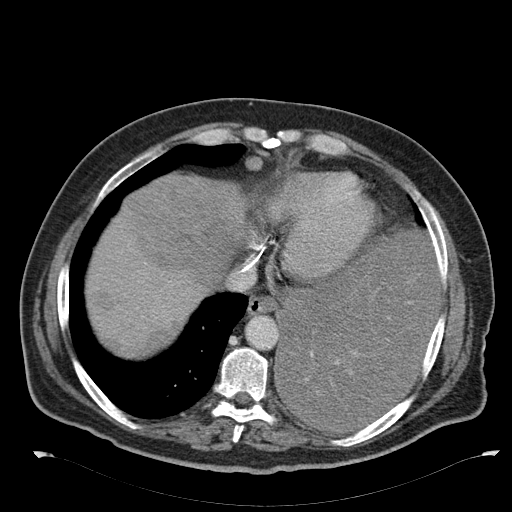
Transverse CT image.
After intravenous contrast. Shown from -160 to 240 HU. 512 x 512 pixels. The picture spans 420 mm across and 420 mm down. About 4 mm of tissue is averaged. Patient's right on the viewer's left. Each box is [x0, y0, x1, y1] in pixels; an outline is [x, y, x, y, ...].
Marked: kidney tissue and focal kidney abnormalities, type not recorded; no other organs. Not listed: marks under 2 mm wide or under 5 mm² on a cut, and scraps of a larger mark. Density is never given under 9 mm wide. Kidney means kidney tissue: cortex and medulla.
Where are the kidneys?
No kidney is on this slice, which lies roughly 9 cm above the level of the kidneys.
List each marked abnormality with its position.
None.